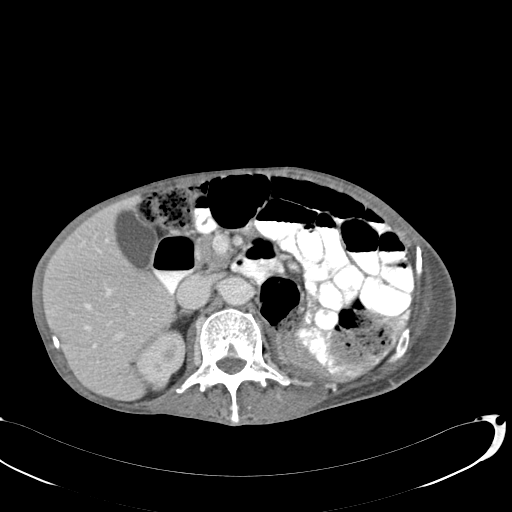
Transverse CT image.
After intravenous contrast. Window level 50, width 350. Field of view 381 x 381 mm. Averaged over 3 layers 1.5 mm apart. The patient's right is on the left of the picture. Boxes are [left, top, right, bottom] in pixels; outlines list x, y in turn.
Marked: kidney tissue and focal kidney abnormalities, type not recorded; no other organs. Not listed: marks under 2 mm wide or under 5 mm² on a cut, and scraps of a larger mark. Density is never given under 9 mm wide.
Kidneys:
Right kidney tissue: outline [166, 332, 176, 332, 182, 338, 185, 346, 184, 362, 178, 370, 171, 375, 168, 380, 168, 384, 161, 389, 156, 389, 137, 369, 137, 362, 142, 352, 152, 341, 161, 334]; the slice crosses its upper third. No left kidney on this image.
No focal abnormality is marked in the right kidney on this image.